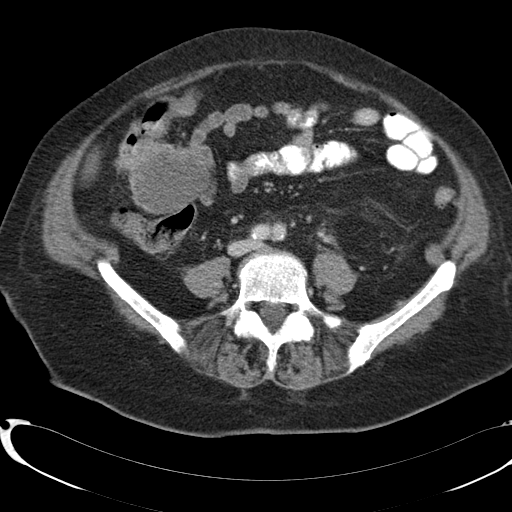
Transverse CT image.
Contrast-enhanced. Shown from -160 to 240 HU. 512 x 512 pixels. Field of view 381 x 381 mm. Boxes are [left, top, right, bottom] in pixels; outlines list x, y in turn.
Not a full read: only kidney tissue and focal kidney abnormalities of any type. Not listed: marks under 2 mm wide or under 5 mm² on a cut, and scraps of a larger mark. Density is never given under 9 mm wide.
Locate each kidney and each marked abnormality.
No kidney is on this slice, which lies less than 3 cm below the level of the kidneys.